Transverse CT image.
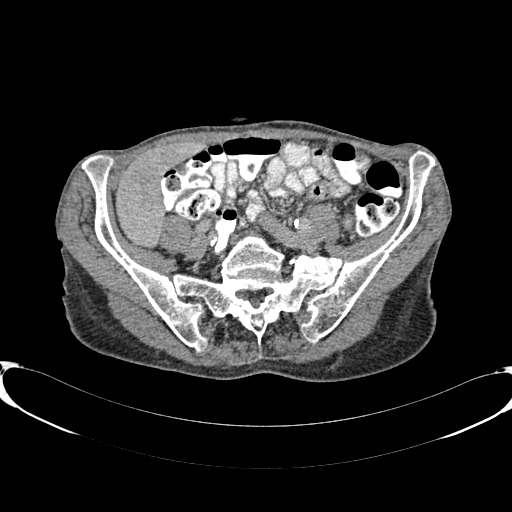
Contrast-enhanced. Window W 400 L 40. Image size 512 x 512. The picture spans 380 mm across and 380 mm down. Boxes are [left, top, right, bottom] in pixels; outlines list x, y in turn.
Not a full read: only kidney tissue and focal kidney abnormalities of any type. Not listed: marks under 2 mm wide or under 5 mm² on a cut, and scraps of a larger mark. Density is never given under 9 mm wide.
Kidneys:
This slice is roughly 5 cm below the level of the kidneys and shows no kidney.